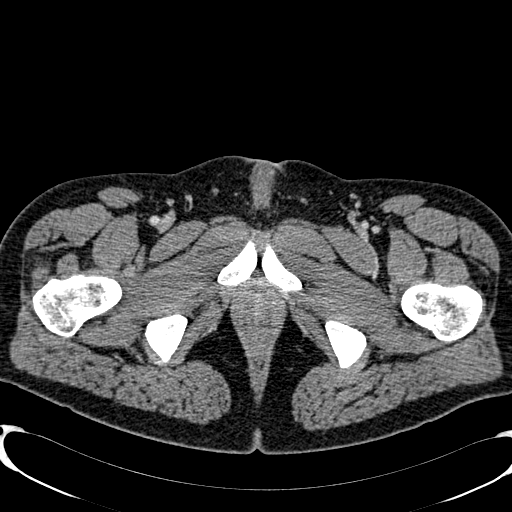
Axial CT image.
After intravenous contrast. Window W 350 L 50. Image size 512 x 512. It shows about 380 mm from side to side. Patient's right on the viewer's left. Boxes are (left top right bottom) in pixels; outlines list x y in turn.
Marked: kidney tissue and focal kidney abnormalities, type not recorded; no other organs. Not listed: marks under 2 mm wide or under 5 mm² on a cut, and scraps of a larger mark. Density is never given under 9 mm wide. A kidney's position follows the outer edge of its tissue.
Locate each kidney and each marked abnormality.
This slice is about 26 cm below the level of the kidneys and shows no kidney.